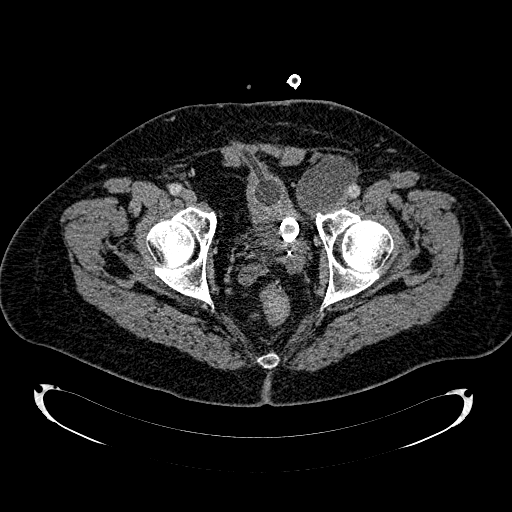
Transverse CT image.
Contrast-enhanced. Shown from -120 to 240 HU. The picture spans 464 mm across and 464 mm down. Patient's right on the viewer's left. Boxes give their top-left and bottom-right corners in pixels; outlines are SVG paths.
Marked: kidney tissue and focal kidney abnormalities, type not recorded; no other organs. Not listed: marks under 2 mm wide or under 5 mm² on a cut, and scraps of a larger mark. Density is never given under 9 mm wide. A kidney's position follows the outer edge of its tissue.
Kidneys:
No kidney is on this slice, which lies roughly 18 cm below the level of the kidneys.